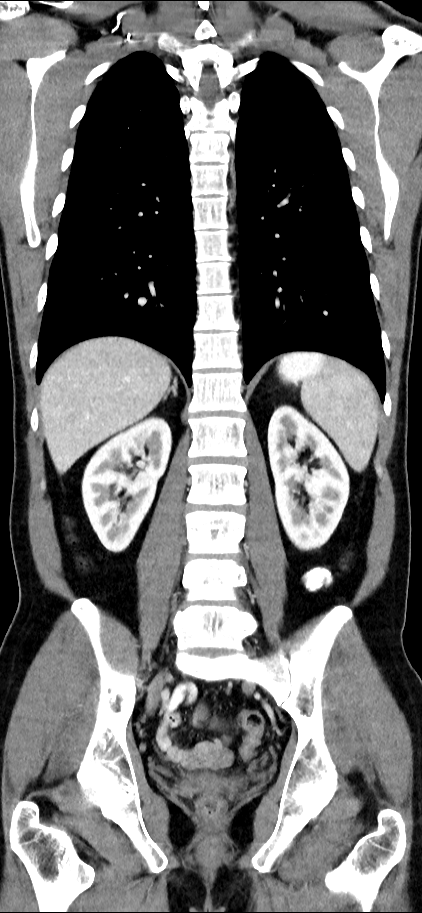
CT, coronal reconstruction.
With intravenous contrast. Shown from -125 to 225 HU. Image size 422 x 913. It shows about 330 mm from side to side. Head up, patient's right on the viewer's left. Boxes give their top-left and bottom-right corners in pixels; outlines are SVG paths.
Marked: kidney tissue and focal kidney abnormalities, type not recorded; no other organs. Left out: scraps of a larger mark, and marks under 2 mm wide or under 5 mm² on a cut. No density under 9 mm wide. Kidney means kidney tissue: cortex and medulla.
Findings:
Right kidney x1=81 y1=416 x2=174 y2=554. Left kidney tissue: x1=266 y1=403 x2=351 y2=552.
No focal lesion is recorded in either kidney on this cut.